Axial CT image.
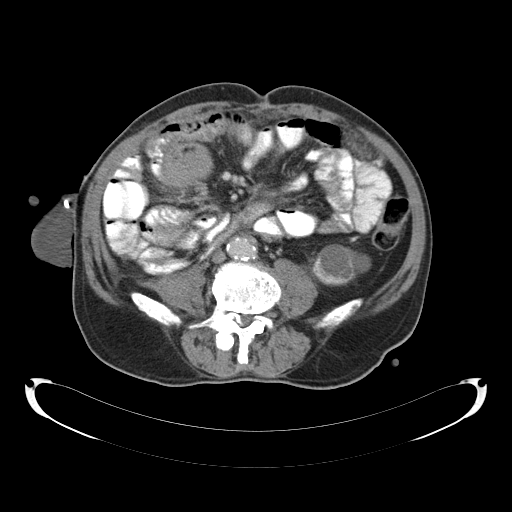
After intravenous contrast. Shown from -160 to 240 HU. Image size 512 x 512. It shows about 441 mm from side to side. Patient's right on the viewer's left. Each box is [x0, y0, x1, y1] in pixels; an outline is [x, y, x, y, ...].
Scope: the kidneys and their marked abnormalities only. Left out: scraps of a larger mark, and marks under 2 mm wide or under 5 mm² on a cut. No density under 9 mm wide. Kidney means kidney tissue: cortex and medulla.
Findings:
No right kidney on this image. Left kidney tissue: outline [318, 254, 320, 254, 320, 265, 323, 272, 327, 276, 333, 276, 336, 278, 346, 279, 350, 275, 351, 268, 354, 269, 356, 274, 355, 275, 356, 276, 350, 283, 342, 286, 332, 286, 321, 283, 315, 275, 313, 265]; the slice crosses its lower pole.
| Finding | Site and notes | Size | Density | Location |
|---|---|---|---|---|
| focal lesion, left kidney | anterolateral part | 45 x 29 mm | average density 15 HU, near water density | outline [331, 244, 341, 245, 351, 250, 355, 254, 368, 255, 371, 259, 370, 270, 368, 272, 357, 274, 355, 273, 352, 265, 350, 276, 347, 279, 326, 276, 323, 273, 320, 266, 320, 252, 324, 247] |